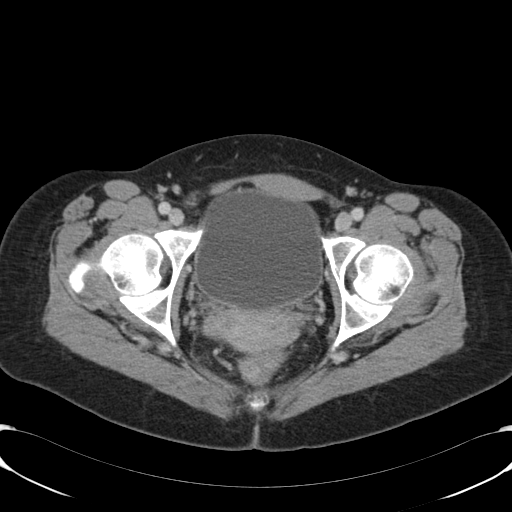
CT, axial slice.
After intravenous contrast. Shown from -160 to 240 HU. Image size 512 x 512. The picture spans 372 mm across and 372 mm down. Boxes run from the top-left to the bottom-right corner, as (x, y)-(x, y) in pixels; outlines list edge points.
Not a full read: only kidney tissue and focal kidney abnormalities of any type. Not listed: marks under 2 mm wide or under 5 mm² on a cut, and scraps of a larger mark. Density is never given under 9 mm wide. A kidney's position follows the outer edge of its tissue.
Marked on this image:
This slice is about 15 cm below the level of the kidneys and shows no kidney.